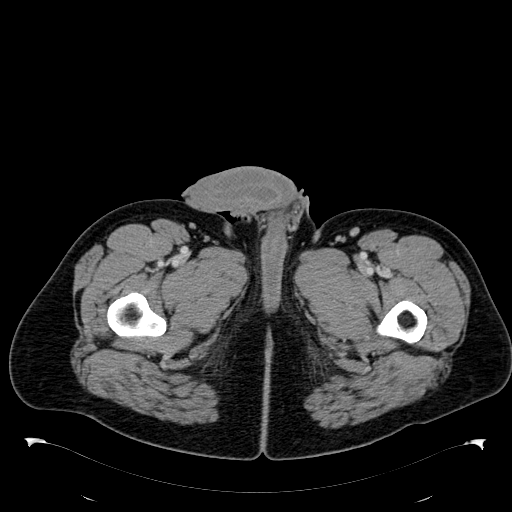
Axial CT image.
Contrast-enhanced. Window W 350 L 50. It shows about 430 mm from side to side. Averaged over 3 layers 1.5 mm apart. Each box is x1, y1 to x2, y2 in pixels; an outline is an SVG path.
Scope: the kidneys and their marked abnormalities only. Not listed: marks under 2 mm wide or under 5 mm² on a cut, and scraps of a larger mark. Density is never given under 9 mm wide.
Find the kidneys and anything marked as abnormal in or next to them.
The slice lies below the level of the kidneys, by about 28 cm; no kidney tissue is cut.